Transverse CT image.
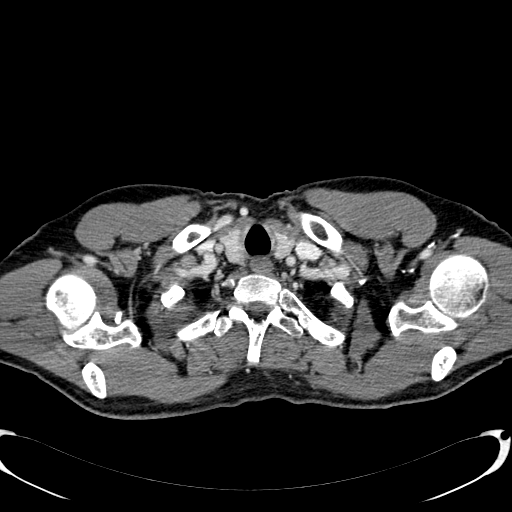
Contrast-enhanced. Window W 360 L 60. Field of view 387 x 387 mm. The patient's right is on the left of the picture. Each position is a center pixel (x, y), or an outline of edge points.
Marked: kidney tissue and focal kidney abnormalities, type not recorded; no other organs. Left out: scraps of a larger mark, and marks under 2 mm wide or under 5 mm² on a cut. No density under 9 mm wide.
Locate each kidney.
No kidney is on this slice, which lies roughly 24 cm above the level of the kidney.
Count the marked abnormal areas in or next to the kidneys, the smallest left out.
None.